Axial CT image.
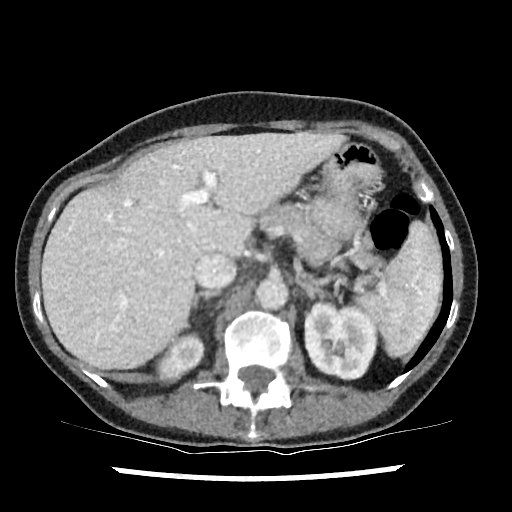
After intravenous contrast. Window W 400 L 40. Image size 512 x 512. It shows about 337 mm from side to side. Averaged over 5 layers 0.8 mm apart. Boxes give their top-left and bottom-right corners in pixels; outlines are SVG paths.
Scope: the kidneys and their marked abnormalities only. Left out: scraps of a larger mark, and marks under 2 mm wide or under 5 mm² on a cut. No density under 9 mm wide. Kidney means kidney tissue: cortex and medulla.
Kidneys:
The right renal parenchyma is at x1=156 y1=334 x2=206 y2=385, at the level of its upper pole. Left kidney x1=303 y1=302 x2=379 y2=382, cut through its upper pole.
No lesion is recorded in either kidney on this cut.